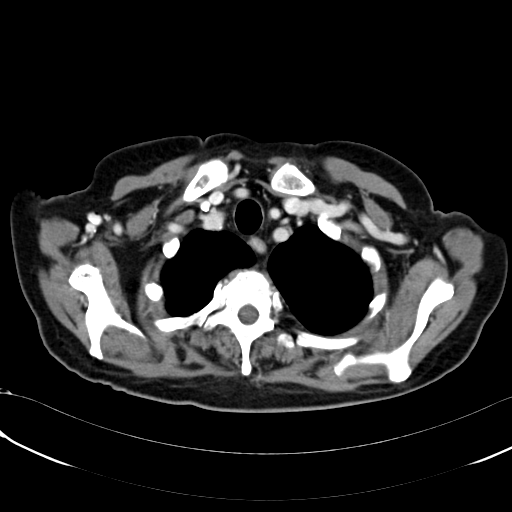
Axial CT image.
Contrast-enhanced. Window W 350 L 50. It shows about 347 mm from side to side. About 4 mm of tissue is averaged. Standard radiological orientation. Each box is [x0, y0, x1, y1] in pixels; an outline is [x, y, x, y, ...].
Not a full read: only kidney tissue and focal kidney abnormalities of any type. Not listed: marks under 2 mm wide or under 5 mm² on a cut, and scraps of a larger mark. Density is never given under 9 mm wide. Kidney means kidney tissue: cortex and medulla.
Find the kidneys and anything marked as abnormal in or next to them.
No kidney is on this slice, which lies about 20 cm above the level of the kidneys.